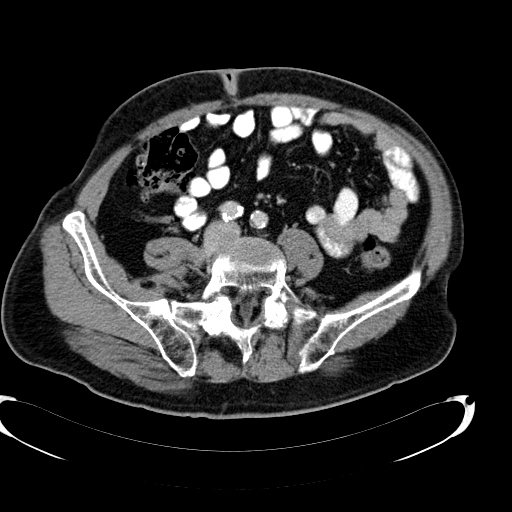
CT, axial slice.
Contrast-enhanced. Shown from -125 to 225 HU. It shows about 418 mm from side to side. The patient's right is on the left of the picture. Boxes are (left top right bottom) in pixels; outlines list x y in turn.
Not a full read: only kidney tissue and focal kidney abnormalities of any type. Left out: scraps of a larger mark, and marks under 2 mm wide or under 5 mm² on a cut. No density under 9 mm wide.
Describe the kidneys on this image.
The slice lies below the level of the kidneys, by roughly 5 cm; no kidney tissue is cut.